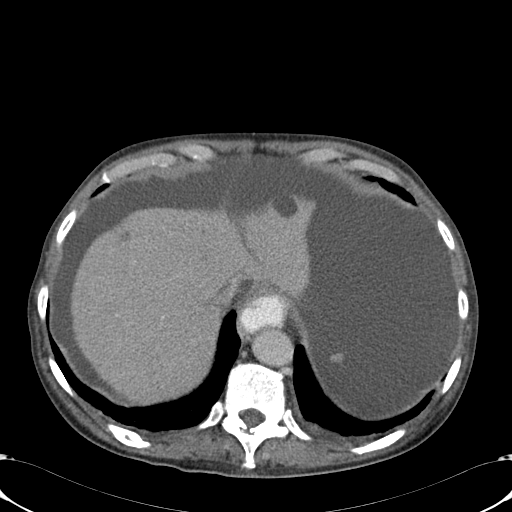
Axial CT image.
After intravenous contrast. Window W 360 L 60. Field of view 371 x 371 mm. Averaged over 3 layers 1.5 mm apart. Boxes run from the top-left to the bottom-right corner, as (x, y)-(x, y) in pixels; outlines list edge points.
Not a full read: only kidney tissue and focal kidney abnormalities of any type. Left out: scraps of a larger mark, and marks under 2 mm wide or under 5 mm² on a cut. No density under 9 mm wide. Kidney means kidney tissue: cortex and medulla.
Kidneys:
No kidney is on this slice, which lies about 7 cm above the level of the kidneys.